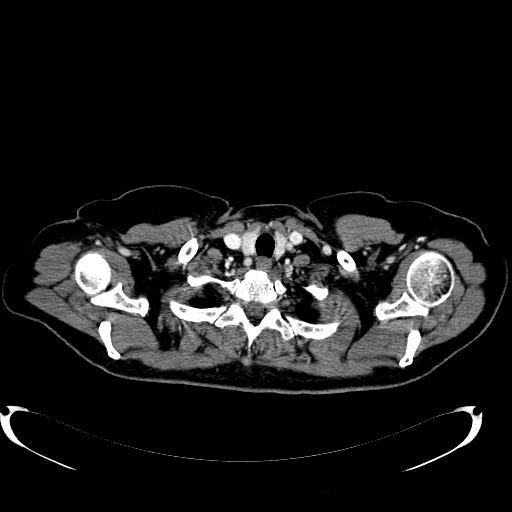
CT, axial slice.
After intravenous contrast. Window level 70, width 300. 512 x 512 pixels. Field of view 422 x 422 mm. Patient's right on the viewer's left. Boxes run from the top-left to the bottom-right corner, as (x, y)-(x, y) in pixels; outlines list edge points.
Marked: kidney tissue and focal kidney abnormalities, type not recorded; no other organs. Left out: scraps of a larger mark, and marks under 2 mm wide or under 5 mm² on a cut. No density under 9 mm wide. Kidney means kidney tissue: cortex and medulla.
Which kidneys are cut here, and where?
No kidney is on this slice, which lies about 22 cm above the level of the kidneys.
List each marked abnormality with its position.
None.